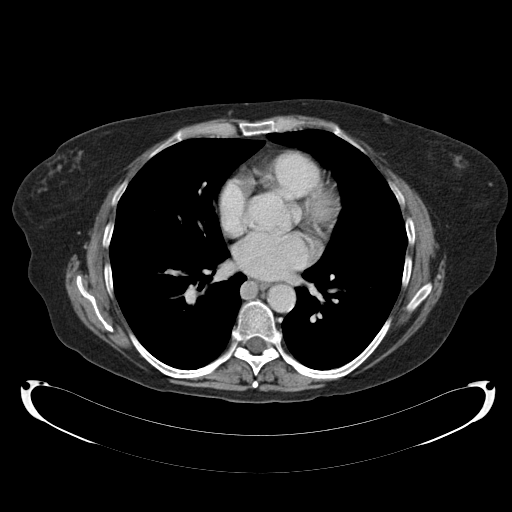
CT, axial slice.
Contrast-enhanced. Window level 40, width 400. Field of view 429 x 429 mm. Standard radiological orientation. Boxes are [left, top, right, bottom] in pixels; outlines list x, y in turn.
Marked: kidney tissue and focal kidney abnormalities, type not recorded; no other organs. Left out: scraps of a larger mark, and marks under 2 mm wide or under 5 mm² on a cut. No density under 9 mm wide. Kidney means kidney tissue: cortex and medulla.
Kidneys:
No kidney is on this slice, which lies about 11 cm above the level of the kidney.